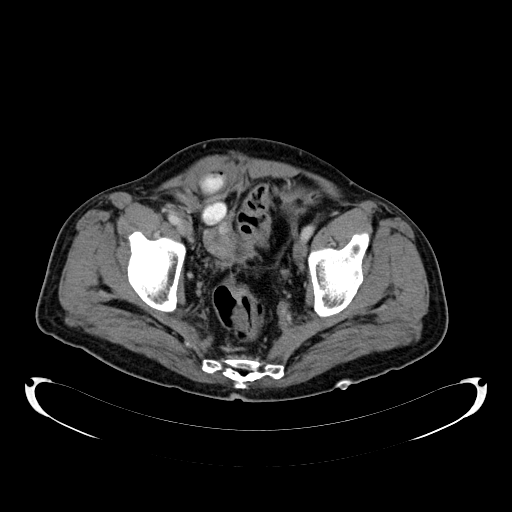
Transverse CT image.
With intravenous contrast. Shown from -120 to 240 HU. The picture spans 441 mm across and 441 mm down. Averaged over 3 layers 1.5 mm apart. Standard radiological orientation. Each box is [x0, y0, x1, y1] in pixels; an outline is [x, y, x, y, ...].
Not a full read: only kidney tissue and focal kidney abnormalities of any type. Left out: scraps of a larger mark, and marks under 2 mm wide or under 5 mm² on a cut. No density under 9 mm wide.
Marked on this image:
No kidney is on this slice, which lies roughly 9 cm below the level of the kidneys.